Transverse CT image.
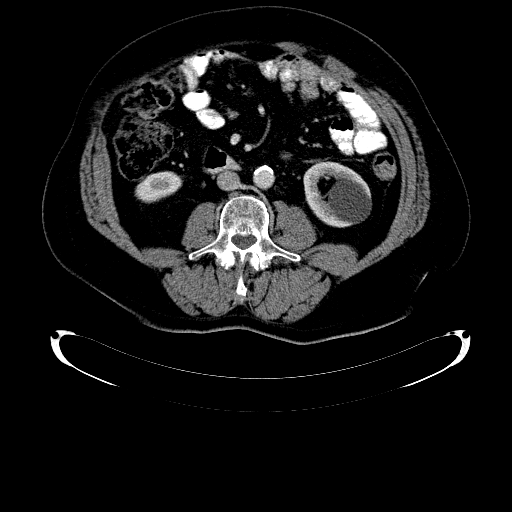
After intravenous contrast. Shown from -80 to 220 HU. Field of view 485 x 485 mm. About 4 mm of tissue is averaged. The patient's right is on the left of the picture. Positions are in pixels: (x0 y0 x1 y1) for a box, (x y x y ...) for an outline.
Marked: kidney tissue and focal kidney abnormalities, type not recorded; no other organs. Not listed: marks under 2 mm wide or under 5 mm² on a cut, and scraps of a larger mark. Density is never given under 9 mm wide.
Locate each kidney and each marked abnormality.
Right kidney tissue: outline (158 172 173 172 177 174 182 178 183 181 182 187 175 193 157 202 146 203 139 200 136 195 137 185 148 175); the slice crosses its lower pole. Left kidney tissue: outline (322 162 334 162 352 169 363 179 369 189 371 190 372 198 366 193 363 187 355 181 338 181 334 177 330 176 323 177 320 180 318 185 320 194 324 199 328 200 329 208 331 211 343 221 349 223 350 226 348 227 335 227 326 224 315 214 306 201 304 190 304 175 310 167).
| Finding | Site and notes | Size | Density | Location |
|---|---|---|---|---|
| focal lesion, left kidney | posterolateral part | 45 mm | attenuation near 10 HU, close to water in density | outline (342 180 356 181 361 184 372 200 372 209 369 216 360 223 349 224 344 222 334 215 329 209 329 195 326 193 328 193 337 182) |